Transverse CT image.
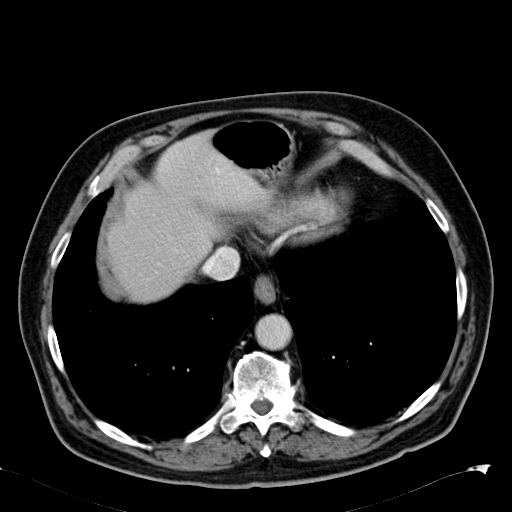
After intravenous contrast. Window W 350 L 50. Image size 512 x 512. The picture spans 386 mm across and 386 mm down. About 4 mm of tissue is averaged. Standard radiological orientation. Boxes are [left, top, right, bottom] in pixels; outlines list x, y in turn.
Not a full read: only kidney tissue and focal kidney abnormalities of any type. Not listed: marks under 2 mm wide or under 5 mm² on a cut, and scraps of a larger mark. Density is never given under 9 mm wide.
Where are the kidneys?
This slice is about 8 cm above the level of the kidney and shows no kidney.
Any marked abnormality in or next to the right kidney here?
No.
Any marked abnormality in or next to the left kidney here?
No.